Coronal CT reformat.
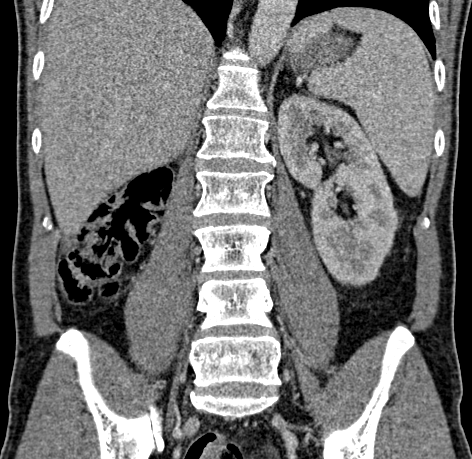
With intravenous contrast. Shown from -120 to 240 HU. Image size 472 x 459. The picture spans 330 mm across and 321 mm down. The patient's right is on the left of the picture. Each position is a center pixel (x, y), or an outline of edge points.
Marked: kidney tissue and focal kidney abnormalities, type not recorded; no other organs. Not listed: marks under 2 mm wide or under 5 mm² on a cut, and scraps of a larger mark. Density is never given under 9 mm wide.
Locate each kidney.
The right renal fossa holds no kidney. Left kidney tissue: outline (292, 95) (305, 95) (308, 97) (313, 97) (315, 99) (319, 99) (325, 102) (328, 105) (339, 107) (345, 112) (347, 112) (358, 123) (358, 125) (361, 127) (361, 131) (370, 141) (371, 145) (376, 152) (377, 159) (381, 165) (382, 171) (390, 187) (392, 193) (392, 201) (394, 203) (398, 215) (398, 226) (395, 232) (394, 242) (392, 244) (390, 252) (380, 268) (380, 272) (377, 277) (365, 286) (353, 286) (340, 282) (328, 270) (318, 252) (318, 248) (315, 245) (314, 229) (312, 227) (311, 217) (312, 197) (314, 195) (314, 192) (308, 187) (299, 183) (296, 179) (292, 177) (289, 173) (288, 168) (285, 165) (285, 161) (279, 149) (279, 107) (285, 99).
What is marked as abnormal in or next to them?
No lesion is recorded in the left kidney on this cut.